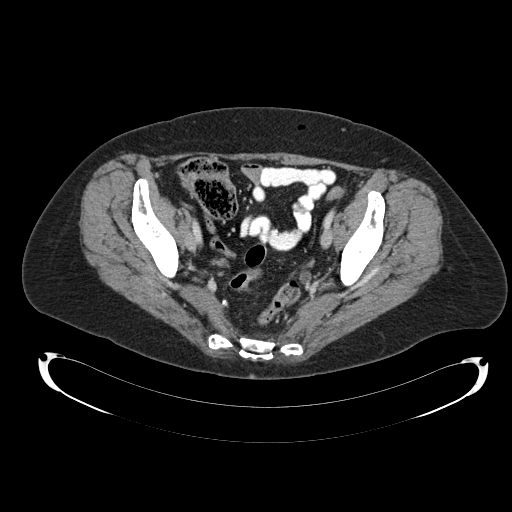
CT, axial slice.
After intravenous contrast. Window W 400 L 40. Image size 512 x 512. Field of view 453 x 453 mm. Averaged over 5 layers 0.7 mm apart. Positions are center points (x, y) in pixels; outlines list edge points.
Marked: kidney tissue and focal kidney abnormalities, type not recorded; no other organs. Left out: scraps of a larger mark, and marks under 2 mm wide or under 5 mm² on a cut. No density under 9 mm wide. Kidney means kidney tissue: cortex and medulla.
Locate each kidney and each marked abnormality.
The slice lies below the level of the kidneys, by roughly 10 cm; no kidney tissue is cut.